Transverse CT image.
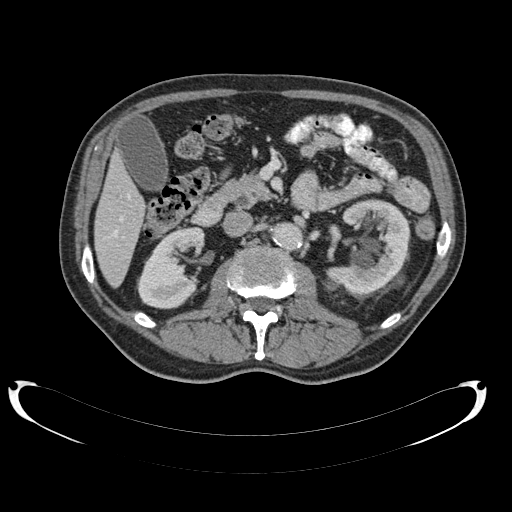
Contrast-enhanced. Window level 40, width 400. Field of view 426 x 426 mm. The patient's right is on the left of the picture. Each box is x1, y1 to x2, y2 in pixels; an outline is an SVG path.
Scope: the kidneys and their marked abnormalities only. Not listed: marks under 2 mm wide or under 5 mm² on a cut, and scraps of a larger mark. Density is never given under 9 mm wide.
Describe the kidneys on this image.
Right kidney x1=137 y1=226 x2=206 y2=311. Left kidney tissue: outline M372 200L383 201L397 208L402 213L409 226V243L405 260L401 268L403 273H398L391 281V285H388L369 296H351L352 295L341 285L331 280L326 271L333 266L348 265L351 262V260L362 268H370L375 264V261L380 260L387 245V235L390 230L386 222L381 217L372 215L360 220L356 224H348L343 217L346 210L355 204L362 201Z.
Focal lesion of the left kidney, 27 by 27 mm, at x1=350 y1=236 x2=382 y2=269; mean about 10 HU, near water density. 8 by 4 mm focal lesion of the left kidney, at x1=354 y1=294 x2=366 y2=301. The left kidney has a focal lesion of 14 by 10 mm, at x1=390 y1=272 x2=407 y2=290; average density 5 HU, close to water in density, lower than the kidney tissue beside it (about 135 HU).
No focal abnormality is marked in the right kidney on this image.